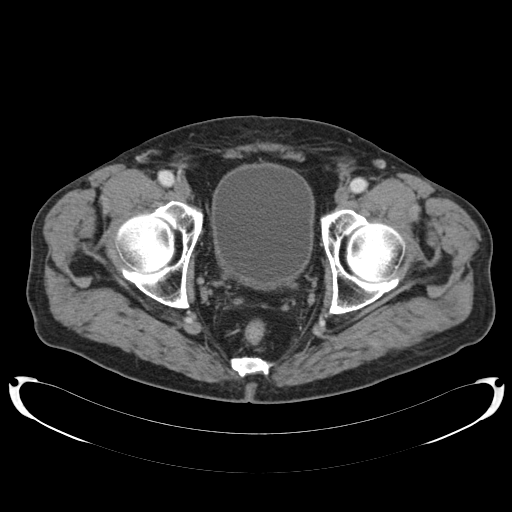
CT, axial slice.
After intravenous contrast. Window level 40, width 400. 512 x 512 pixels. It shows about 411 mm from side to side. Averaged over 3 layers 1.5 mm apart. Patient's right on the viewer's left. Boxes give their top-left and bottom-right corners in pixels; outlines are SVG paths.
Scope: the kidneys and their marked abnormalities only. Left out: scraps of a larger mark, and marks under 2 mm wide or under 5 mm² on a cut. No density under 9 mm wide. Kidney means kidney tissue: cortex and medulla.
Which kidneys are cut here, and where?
No kidney is on this slice, which lies about 14 cm below the level of the kidneys.
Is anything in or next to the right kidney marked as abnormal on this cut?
No.
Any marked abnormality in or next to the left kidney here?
No.